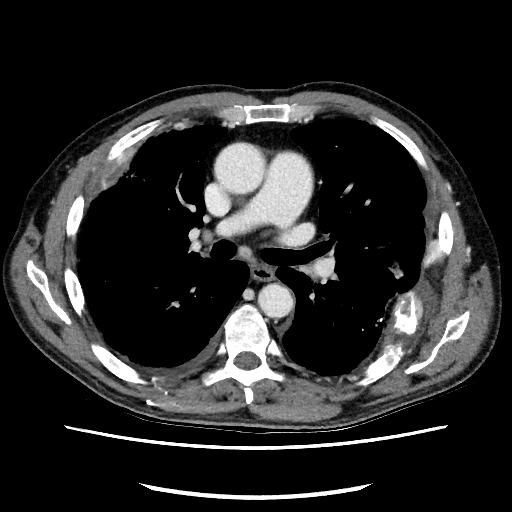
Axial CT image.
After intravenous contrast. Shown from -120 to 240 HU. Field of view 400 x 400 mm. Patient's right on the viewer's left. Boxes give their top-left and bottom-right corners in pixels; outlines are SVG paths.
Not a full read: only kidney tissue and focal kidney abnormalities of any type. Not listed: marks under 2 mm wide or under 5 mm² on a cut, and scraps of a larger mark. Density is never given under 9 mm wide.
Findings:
No kidney is on this slice, which lies about 13 cm above the level of the kidneys.